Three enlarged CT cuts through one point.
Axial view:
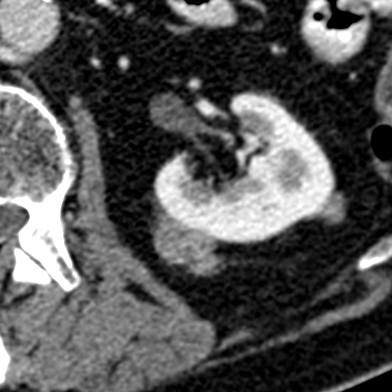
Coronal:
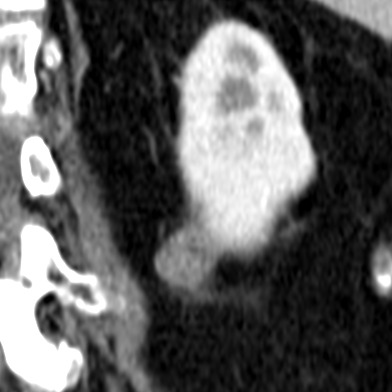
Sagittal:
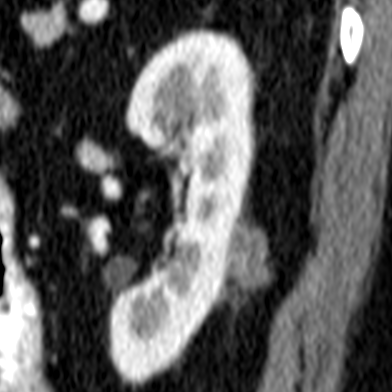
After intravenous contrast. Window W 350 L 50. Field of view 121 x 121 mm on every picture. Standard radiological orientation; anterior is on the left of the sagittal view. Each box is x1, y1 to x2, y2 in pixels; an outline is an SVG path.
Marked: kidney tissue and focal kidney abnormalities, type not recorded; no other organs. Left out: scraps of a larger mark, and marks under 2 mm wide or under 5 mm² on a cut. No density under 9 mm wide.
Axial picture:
Left kidney tissue: outline M242 92H257L261 95H268L314 134L319 146L324 149L326 158L334 174V192L324 202V207L321 210L276 235L253 243H222L207 238L202 231L196 230L189 223H182L175 216L169 215L163 210L156 197V175L171 158L180 153L188 168L200 180H207L209 187L216 193H219L232 180L241 178L248 169L249 160L254 155H259L265 151L258 134L231 112V100Z.
24 x 15 mm focal abnormality of the left kidney, posteromedial part, at x1=151 y1=209 x2=218 y2=277; attenuation near 60 HU, darker than the nearby kidney tissue (about 185 HU).
The left kidney has a focal abnormality of 9 x 8 mm, lateral part, at x1=319 y1=191 x2=348 y2=222.
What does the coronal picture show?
Left kidney x1=175 y1=15 x2=320 y2=251.
24 x 19 mm focal abnormality of the left kidney, at x1=154 y1=226 x2=216 y2=303.
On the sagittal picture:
Left kidney tissue: outline M194 29H212L227 34L245 55L253 89L254 134L251 140V173L243 204L235 226L230 231L229 252L224 263L225 272L221 284V294L213 303L202 323L176 360L155 376L142 381H133L126 378L116 367L112 354L109 322L112 306L116 297L121 292L141 285L150 273L172 258L174 254L176 227L185 215V196L189 183L187 170L193 168L186 166L184 163L190 149L185 134L176 126L169 132L163 145L143 144L139 135L135 131L128 129L126 121L128 102L143 68L151 58L164 44Z.
- 23 x 16 mm focal abnormality of the left kidney, posterior part, at x1=222 y1=226 x2=271 y2=302.
Axial x1=151 y1=209 x2=218 y2=277, coronal x1=154 y1=226 x2=216 y2=303 and sagittal x1=222 y1=226 x2=271 y2=302 show the same focal abnormality: left kidney, posteromedial mid portion, 20 x 20 x 23 mm (transverse x AP x craniocaudal).